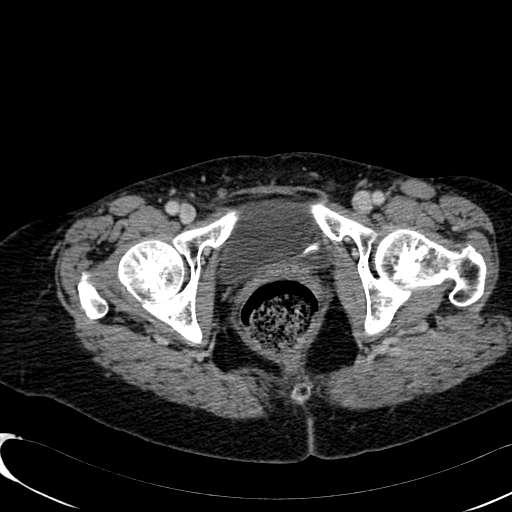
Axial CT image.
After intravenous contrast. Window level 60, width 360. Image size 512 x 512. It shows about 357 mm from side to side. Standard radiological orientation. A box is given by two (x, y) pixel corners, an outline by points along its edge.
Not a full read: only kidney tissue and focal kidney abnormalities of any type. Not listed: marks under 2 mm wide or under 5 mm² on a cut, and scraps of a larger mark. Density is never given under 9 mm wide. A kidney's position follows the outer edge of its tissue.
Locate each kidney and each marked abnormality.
The slice lies below the level of the kidneys, by about 17 cm; no kidney tissue is cut.